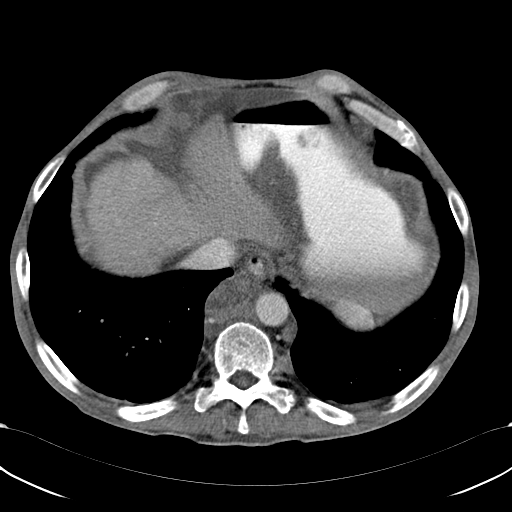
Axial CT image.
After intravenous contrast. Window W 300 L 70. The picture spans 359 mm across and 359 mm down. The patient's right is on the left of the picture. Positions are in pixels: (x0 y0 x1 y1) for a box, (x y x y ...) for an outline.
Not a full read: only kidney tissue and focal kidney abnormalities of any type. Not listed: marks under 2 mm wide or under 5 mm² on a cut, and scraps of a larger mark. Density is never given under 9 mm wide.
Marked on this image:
The slice lies above the level of the kidney, by roughly 8 cm; no kidney tissue is cut.